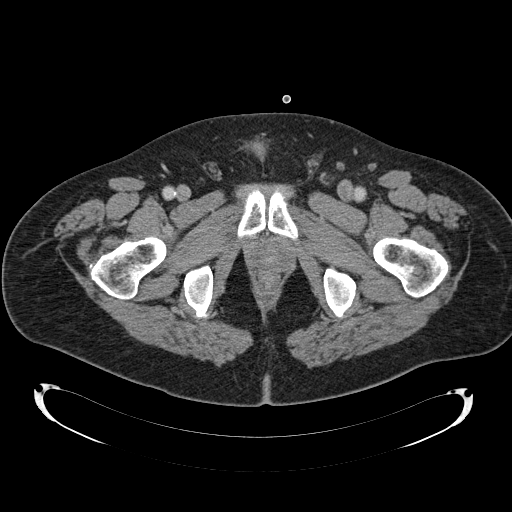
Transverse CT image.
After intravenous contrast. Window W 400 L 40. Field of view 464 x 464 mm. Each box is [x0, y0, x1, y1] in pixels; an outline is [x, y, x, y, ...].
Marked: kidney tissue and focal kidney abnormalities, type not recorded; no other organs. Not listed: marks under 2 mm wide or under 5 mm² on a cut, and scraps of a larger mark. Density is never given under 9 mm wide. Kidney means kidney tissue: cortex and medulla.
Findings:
The slice lies below the level of the kidneys, by roughly 22 cm; no kidney tissue is cut.